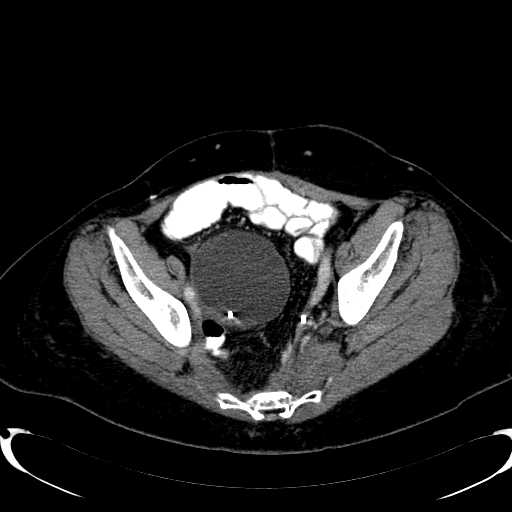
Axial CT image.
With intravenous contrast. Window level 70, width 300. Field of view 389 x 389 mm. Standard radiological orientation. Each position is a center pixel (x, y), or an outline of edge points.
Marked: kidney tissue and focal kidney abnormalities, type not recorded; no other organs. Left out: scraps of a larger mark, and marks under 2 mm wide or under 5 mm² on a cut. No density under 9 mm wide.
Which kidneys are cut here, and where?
The slice lies below the level of the kidneys, by roughly 13 cm; no kidney tissue is cut.
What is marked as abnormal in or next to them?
None.